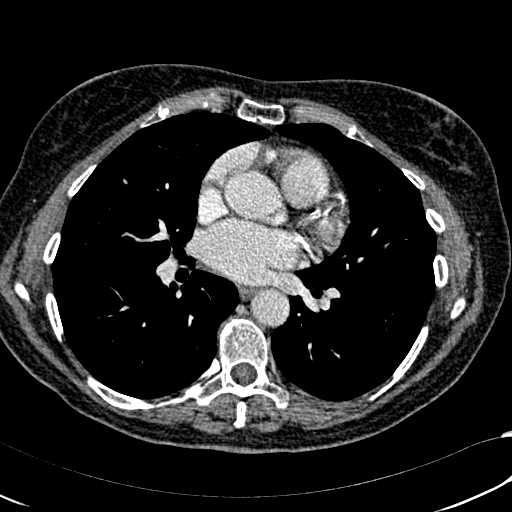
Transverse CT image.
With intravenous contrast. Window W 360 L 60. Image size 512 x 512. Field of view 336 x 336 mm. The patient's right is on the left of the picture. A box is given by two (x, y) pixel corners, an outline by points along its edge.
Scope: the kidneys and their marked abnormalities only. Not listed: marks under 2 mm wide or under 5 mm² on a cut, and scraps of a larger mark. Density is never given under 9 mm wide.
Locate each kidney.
This slice is about 12 cm above the level of the kidneys and shows no kidney.
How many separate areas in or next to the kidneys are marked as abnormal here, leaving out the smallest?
None.